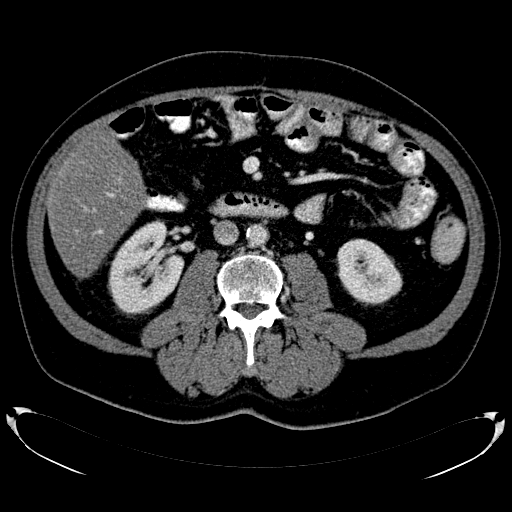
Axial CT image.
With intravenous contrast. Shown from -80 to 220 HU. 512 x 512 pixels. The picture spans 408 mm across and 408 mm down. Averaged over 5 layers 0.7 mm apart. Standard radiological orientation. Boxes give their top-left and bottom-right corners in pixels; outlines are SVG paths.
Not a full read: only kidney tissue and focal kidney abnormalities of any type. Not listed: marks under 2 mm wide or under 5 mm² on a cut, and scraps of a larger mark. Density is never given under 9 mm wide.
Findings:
The right renal parenchyma is at x1=108 y1=219 x2=186 y2=316; the slice crosses its middle third. Left kidney x1=336 y1=236 x2=405 y2=306; the slice crosses its lower third.
No focal lesion is recorded in either kidney on this cut.